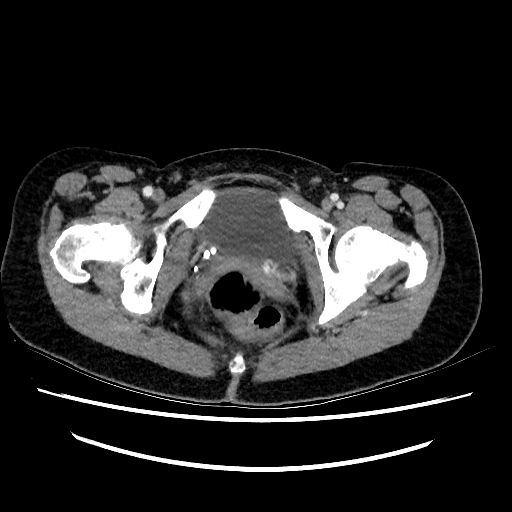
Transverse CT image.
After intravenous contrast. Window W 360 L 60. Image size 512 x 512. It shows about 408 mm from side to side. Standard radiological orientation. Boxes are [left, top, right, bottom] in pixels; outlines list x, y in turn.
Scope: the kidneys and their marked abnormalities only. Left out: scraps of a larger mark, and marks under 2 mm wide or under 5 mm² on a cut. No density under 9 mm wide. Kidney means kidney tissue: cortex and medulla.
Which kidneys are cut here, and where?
This slice is roughly 20 cm below the level of the kidneys and shows no kidney.
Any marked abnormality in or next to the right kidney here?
No.
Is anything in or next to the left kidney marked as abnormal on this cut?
No.